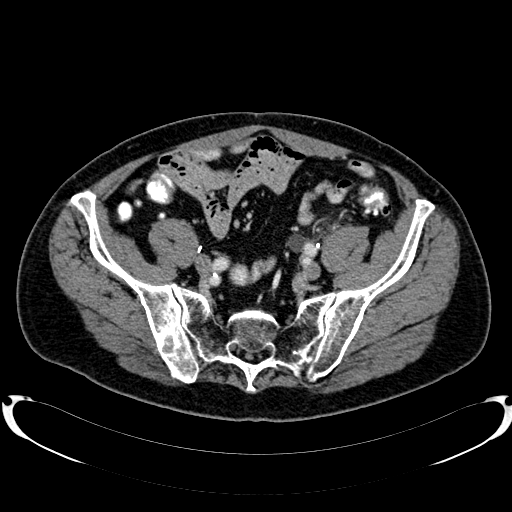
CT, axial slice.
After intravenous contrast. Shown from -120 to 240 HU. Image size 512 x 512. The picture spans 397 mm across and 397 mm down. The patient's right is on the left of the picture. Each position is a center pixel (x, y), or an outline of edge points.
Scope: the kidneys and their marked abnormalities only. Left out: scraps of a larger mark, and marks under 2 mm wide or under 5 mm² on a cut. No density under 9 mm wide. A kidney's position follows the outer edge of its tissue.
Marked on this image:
This slice is roughly 8 cm below the level of the kidneys and shows no kidney.